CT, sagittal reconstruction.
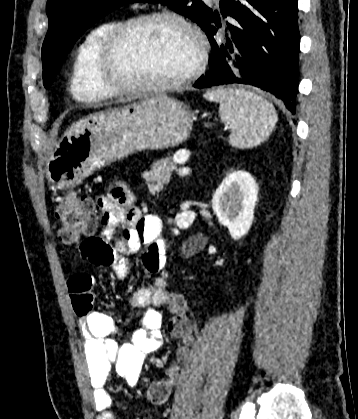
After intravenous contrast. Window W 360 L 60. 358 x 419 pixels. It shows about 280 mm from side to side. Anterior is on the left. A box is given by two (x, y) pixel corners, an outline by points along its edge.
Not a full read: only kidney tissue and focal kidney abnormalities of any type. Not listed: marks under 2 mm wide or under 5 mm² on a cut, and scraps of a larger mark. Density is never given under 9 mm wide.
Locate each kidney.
Left kidney tissue: outline (240, 169) (247, 171) (254, 178) (255, 182) (258, 185) (258, 199) (256, 201) (254, 210) (254, 219) (249, 231) (245, 236) (239, 240) (234, 240) (230, 235) (228, 229) (221, 224) (217, 216) (214, 214) (212, 209) (212, 197) (214, 192) (222, 182) (222, 180) (226, 177) (226, 175) (230, 173) (232, 170).
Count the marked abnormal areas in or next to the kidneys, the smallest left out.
None.
The left kidney shows no marked focal lesion here.